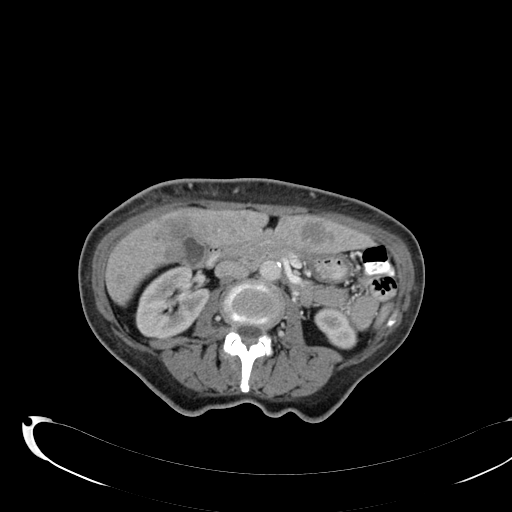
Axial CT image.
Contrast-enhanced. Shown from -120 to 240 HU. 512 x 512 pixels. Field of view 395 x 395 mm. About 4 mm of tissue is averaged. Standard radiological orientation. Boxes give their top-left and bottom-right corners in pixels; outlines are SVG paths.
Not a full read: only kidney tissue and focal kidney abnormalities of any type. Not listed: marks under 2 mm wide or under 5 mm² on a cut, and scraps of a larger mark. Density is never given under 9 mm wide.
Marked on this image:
Right kidney tissue: x1=136 y1=265 x2=211 y2=339, cut through its middle third. Left kidney x1=314 y1=308 x2=358 y2=350; the slice crosses its lower third.
No focal lesion is recorded in either kidney on this cut.